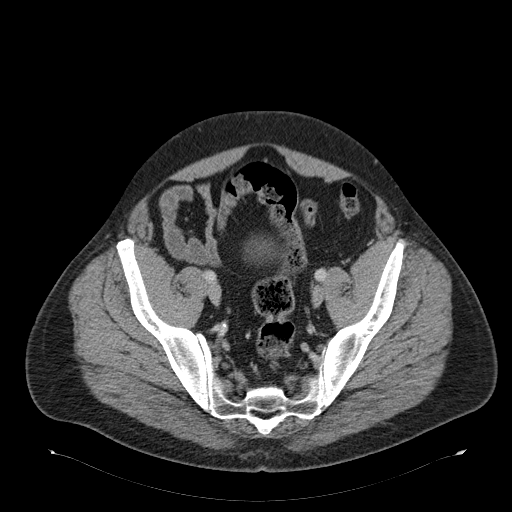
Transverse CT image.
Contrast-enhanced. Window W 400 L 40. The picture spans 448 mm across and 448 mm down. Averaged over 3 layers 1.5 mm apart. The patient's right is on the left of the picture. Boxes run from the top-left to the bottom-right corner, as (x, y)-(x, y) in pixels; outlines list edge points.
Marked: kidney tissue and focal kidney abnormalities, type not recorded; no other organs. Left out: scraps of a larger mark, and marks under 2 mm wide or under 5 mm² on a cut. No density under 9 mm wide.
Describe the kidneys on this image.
The slice lies below the level of the kidneys, by about 14 cm; no kidney tissue is cut.